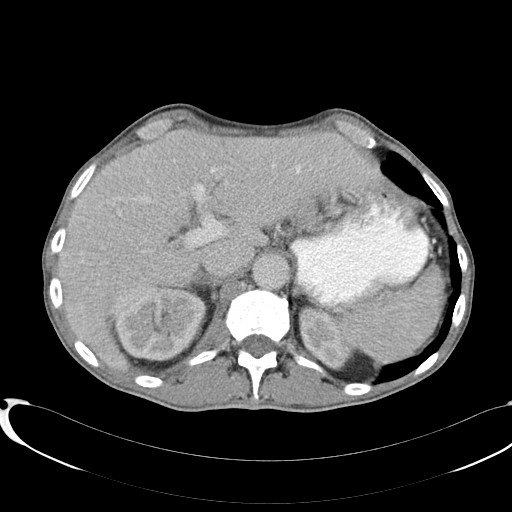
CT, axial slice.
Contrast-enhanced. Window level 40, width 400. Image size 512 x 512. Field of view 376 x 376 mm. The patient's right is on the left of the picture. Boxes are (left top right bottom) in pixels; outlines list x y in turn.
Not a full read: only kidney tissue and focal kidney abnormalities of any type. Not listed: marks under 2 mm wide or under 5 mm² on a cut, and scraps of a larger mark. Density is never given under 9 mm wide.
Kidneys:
Right kidney (110 280 207 363). Left kidney (298 306 354 370); the slice crosses its upper pole.
No focal abnormality is recorded in either kidney on this cut.